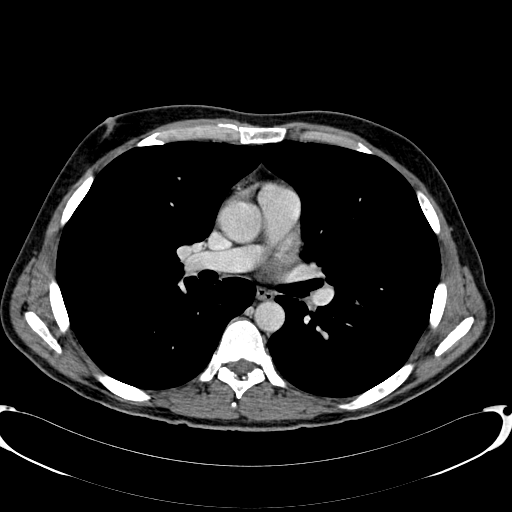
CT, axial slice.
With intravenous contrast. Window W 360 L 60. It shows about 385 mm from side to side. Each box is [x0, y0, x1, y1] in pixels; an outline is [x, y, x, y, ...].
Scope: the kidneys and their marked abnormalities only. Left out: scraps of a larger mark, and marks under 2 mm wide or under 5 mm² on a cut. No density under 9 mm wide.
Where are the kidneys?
The slice lies above the level of the kidneys, by roughly 16 cm; no kidney tissue is cut.
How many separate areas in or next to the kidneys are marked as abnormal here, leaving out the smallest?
None.